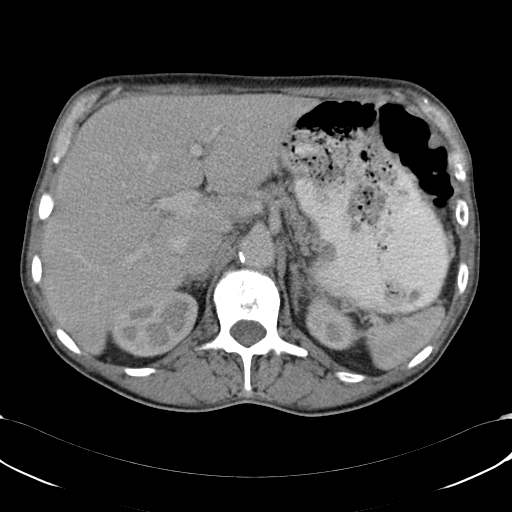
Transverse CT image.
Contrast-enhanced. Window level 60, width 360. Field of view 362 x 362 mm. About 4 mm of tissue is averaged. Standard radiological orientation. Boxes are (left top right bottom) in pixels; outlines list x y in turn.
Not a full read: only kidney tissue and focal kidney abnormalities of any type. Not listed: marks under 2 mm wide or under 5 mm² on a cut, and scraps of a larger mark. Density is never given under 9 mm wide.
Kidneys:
Right kidney tissue: (109 290 200 359), at the level of its upper pole. Left kidney tissue: (305 296 358 353), cut through its upper pole.
No focal abnormality is marked in either kidney on this image.